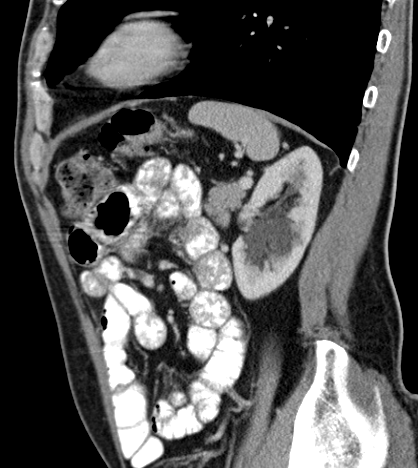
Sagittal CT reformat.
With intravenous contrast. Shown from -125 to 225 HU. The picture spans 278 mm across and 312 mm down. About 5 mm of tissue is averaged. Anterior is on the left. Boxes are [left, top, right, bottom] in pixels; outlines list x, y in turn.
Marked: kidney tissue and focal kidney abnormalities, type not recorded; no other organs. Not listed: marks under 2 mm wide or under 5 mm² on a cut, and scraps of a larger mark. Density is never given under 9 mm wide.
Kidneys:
Left kidney tissue: [230, 143, 324, 302].
Left renal abnormality, at point (280, 245); marked on only a few slices.